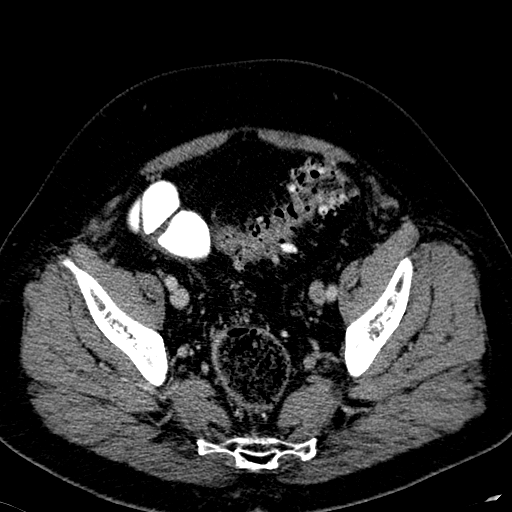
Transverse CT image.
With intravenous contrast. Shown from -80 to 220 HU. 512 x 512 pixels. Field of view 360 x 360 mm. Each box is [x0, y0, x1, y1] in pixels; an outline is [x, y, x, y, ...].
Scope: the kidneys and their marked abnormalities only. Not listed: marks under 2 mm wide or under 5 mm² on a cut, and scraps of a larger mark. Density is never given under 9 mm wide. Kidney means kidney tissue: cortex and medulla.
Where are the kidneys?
The slice lies below the level of the kidneys, by about 13 cm; no kidney tissue is cut.
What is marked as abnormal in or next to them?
None.